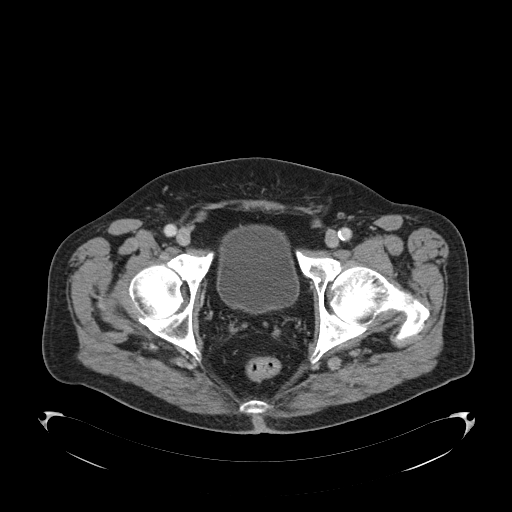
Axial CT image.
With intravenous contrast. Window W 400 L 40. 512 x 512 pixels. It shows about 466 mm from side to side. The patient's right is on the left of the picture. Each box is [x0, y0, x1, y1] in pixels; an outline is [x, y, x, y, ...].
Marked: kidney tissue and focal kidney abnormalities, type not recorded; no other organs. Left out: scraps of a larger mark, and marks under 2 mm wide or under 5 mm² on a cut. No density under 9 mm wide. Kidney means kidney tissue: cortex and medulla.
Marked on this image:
The slice lies below the level of the kidneys, by roughly 20 cm; no kidney tissue is cut.